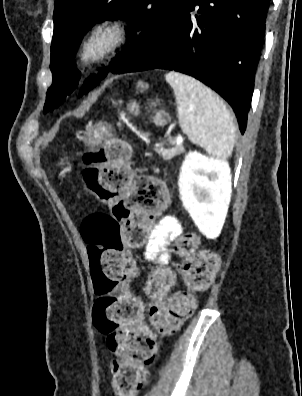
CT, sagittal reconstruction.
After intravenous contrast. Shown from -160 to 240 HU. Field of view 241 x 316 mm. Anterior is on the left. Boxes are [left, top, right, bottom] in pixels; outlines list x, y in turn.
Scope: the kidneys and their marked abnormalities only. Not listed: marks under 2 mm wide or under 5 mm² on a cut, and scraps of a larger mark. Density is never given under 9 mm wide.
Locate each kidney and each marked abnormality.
The left renal parenchyma is at [176, 151, 232, 240].
No focal abnormality is marked in the left kidney on this image.